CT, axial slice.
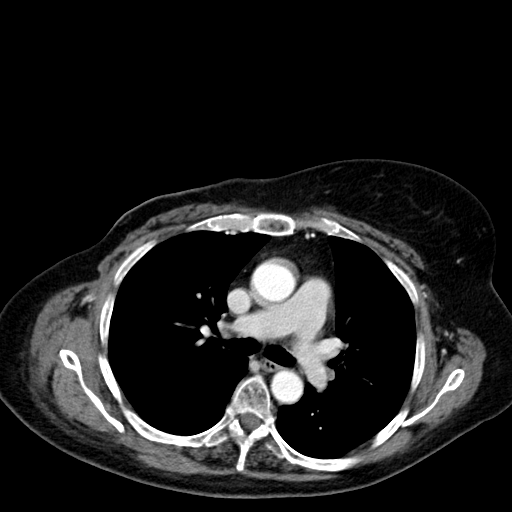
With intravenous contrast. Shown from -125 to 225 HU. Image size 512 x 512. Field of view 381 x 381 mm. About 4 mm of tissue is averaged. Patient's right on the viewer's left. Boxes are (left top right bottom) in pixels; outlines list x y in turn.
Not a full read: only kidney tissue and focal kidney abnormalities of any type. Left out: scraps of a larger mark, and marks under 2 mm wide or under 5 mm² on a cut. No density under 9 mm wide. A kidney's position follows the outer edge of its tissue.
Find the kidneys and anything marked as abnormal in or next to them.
This slice is about 12 cm above the level of the kidneys and shows no kidney.